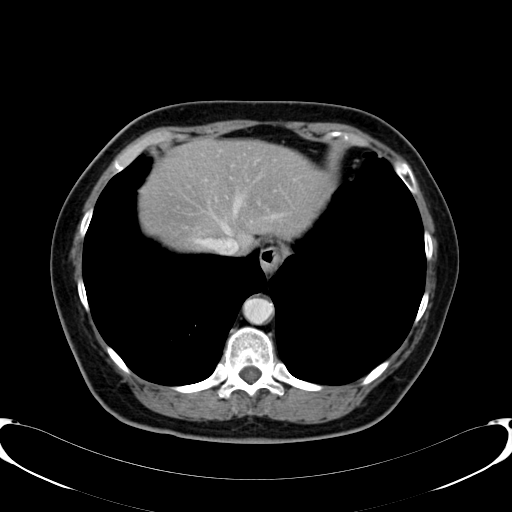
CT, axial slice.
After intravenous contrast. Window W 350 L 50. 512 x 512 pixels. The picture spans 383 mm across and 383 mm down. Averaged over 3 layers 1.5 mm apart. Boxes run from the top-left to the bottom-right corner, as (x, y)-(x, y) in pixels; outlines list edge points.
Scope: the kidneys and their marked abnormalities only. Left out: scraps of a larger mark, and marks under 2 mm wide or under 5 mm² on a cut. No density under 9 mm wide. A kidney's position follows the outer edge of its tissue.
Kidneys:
The slice lies above the level of the kidneys, by about 5 cm; no kidney tissue is cut.